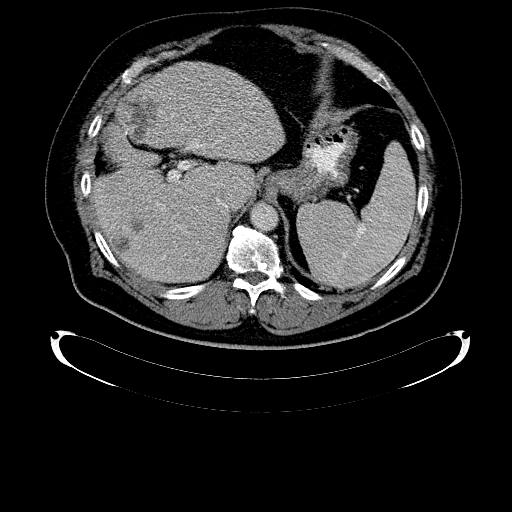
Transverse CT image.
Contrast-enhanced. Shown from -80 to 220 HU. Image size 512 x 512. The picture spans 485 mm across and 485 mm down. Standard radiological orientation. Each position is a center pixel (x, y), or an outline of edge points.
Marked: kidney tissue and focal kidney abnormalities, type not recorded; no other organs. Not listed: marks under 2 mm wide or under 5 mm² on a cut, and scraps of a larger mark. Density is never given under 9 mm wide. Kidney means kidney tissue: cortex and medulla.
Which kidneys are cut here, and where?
No kidney is on this slice, which lies about 3 cm above the level of the kidneys.
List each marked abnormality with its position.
None.